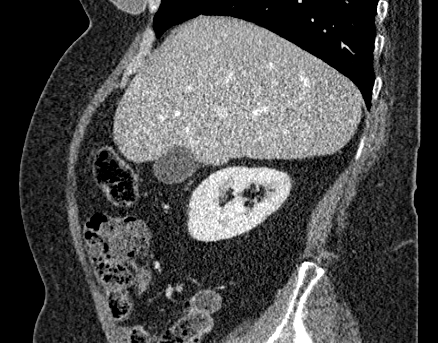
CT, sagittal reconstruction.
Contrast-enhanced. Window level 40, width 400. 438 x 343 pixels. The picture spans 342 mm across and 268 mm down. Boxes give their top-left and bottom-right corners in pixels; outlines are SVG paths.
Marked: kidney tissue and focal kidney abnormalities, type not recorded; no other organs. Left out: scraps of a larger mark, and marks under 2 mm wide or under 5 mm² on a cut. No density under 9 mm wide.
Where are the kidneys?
Right kidney tissue: x1=186 y1=164 x2=294 y2=243.
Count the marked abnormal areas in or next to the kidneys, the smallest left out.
None.
No abnormality is recorded in the right kidney on this cut.